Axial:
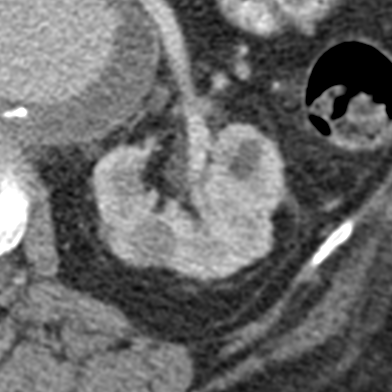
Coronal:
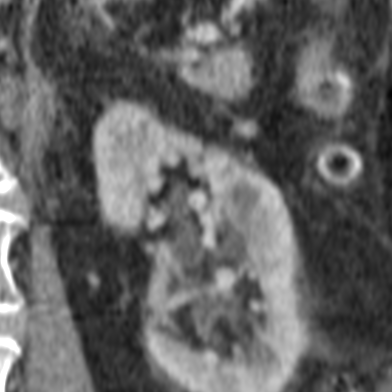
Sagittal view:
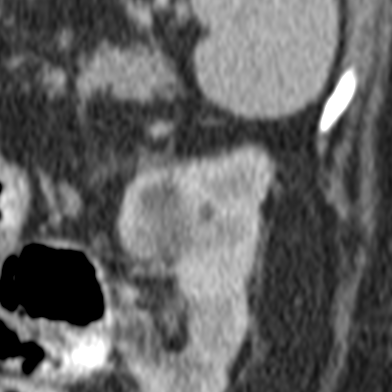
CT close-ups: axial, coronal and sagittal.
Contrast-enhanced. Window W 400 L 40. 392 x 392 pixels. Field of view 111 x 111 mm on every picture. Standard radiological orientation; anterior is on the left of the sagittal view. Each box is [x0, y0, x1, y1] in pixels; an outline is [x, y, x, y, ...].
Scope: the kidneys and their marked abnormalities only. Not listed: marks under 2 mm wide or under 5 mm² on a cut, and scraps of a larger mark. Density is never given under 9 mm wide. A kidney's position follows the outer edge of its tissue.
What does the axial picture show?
Left kidney [91, 118, 288, 285].
Lesion of the left kidney, at [104, 223, 116, 237]; only its edge is cut here. 13 by 9 mm lesion of the left kidney, anterolateral part, at [226, 137, 266, 183].
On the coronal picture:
The left renal parenchyma is at [91, 99, 310, 391].
Lesion of the left kidney, at [151, 324, 174, 338]; seen only at its margin on this cut. Lesion of the left kidney, lateral part, 9 by 8 mm, at [228, 178, 263, 212]. Lesion of the left kidney, at [230, 156, 246, 168]; only its edge is cut here.
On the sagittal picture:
Left kidney tissue: outline [241, 146, 253, 146, 265, 151, 273, 168, 272, 182, 264, 203, 263, 240, 260, 244, 249, 292, 252, 323, 250, 332, 244, 339, 238, 356, 228, 371, 227, 386, 224, 391, 139, 391, 135, 379, 128, 371, 126, 359, 130, 358, 140, 363, 151, 363, 156, 360, 155, 354, 157, 351, 163, 352, 167, 357, 179, 358, 190, 343, 190, 314, 179, 298, 178, 285, 172, 273, 157, 266, 142, 266, 133, 262, 123, 250, 119, 235, 119, 212, 125, 191, 132, 185, 142, 169, 156, 167, 160, 159, 188, 161, 195, 157, 217, 157] (partly outside the picture).
Lesion of the left kidney, anterior lower third, 15 by 11 mm, at [118, 313, 163, 365]. The left kidney has a lesion of 12 by 11 mm, anterior part, at [137, 171, 182, 212]. Lesion of the left kidney, anterior part, 5 by 4 mm, at [139, 155, 161, 170]. Lesion of the left kidney, at [198, 203, 217, 222]; smaller than 5 mm in this plane.
Axial [226, 137, 266, 183], coronal [228, 178, 263, 212] and sagittal [137, 171, 182, 212] show the same lesion: left kidney, anterolateral middle third, 10 x 12 x 11 mm (transverse x AP x craniocaudal).